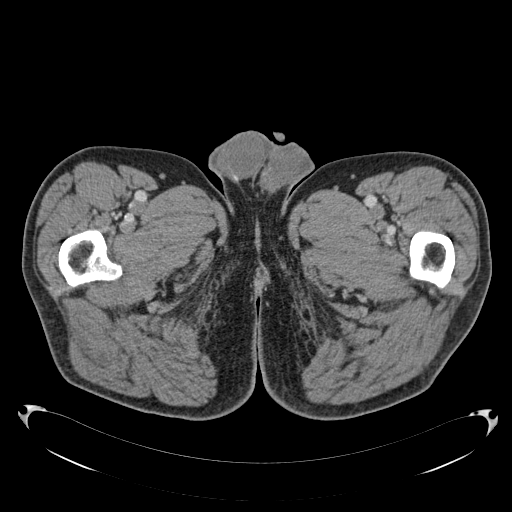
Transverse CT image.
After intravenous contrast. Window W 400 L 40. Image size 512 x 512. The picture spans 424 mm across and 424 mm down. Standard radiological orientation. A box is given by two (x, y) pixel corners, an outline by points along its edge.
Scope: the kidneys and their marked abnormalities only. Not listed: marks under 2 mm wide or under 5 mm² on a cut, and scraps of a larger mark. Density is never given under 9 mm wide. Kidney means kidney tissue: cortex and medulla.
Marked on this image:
This slice is roughly 27 cm below the level of the kidney and shows no kidney.